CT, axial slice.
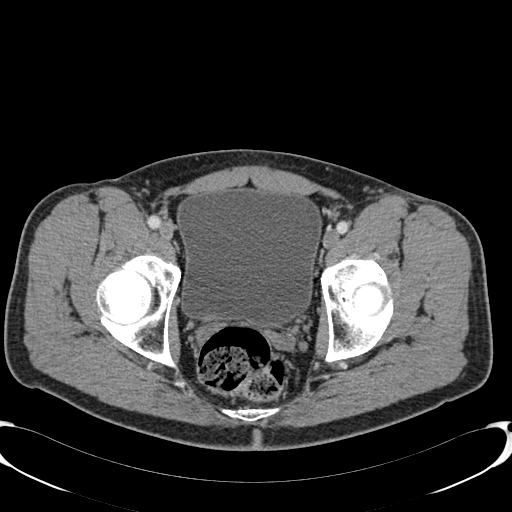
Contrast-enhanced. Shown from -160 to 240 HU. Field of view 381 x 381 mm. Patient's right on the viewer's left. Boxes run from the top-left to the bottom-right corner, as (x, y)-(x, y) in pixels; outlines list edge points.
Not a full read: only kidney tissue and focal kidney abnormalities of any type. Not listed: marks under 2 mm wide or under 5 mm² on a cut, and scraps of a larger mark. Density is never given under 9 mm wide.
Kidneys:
This slice is about 18 cm below the level of the kidneys and shows no kidney.